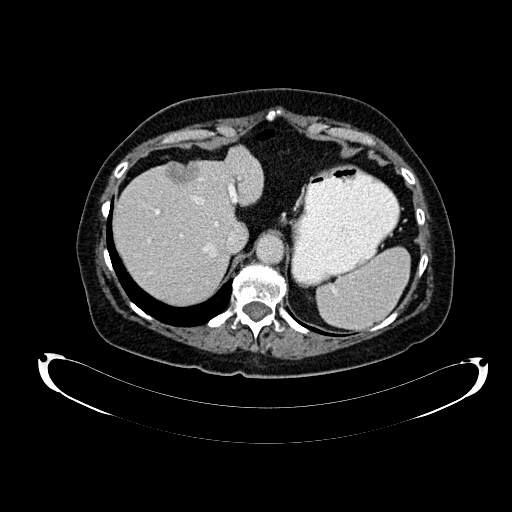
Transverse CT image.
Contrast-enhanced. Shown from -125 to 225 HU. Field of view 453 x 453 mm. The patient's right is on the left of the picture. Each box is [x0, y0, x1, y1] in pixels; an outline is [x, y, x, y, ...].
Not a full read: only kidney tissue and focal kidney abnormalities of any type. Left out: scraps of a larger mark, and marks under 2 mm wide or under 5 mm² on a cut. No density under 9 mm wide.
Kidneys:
This slice is about 3 cm above the level of the kidneys and shows no kidney.